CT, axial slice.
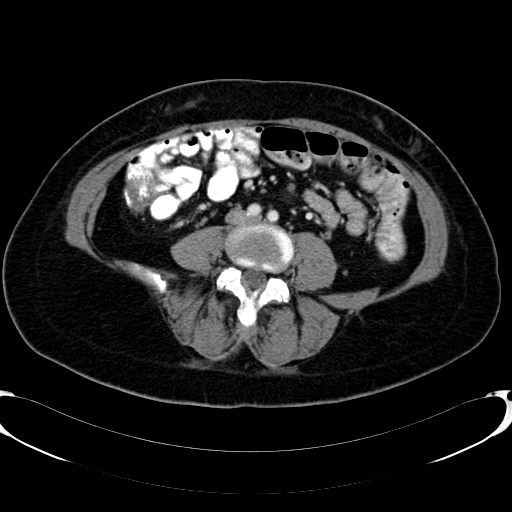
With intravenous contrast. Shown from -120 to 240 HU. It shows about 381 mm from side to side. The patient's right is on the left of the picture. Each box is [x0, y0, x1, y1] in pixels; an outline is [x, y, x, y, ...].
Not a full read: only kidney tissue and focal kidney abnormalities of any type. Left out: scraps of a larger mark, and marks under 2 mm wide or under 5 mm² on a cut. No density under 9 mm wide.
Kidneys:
This slice is less than 3 cm below the level of the kidneys and shows no kidney.